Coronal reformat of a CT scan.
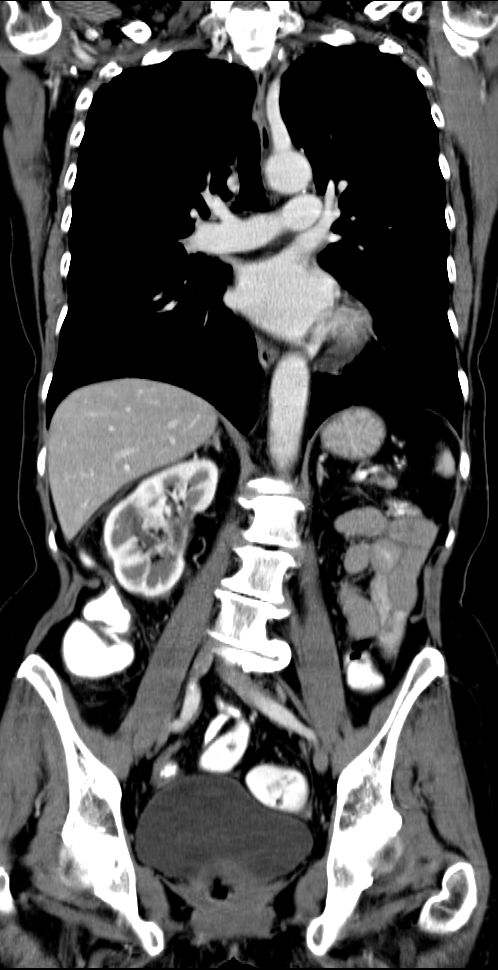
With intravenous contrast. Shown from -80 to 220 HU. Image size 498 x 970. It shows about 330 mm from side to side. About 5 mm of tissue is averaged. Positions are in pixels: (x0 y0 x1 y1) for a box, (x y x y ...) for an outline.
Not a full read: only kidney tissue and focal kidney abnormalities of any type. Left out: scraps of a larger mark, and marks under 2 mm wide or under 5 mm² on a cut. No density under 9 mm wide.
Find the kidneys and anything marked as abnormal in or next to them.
Right kidney tissue: outline (193 459 206 459 217 465 218 479 214 497 205 510 197 514 193 510 186 509 184 501 185 500 182 498 170 497 167 499 164 509 165 513 176 515 183 514 183 517 186 519 184 522 188 524 186 527 188 536 186 539 186 545 182 552 184 568 180 579 173 586 172 592 168 598 141 598 126 591 117 579 115 567 105 544 103 533 106 521 113 508 129 496 141 481 146 480 172 466). The left kidney is absent.
[{"finding": "focal lesion", "kidney": "right", "site": "medial mid portion", "size": "9 x 6 mm", "location": "(182 509 197 520)"},
{"finding": "focal lesion", "kidney": "right", "site": "medial mid portion", "size": "6 x 5 mm", "location": "(182 520 193 531)"}]